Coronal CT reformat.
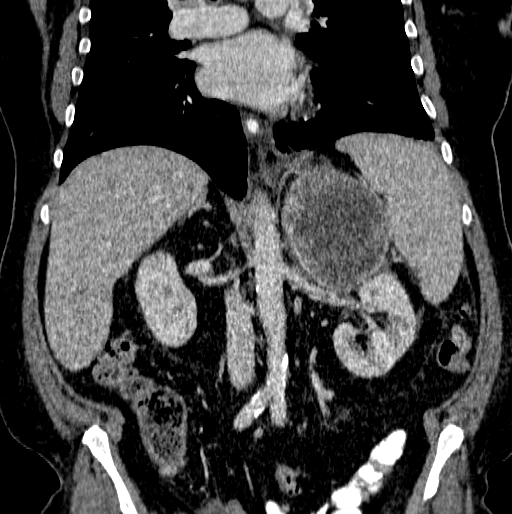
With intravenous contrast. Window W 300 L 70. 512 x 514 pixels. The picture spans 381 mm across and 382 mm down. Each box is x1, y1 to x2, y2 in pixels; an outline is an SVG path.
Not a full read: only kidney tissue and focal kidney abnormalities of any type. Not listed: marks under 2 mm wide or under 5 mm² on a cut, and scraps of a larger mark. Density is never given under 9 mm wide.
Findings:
Right kidney tissue: x1=134 y1=250 x2=198 y2=351. Left kidney tissue: outline M373 276H393L403 286L414 310L415 339L414 343L406 352V354L395 364L386 375H383L377 379H362L358 375H354L351 371H349L340 361L339 356L336 353L335 344L333 342V333L340 323H349L352 325L355 331V344L362 351H365L368 348V343L370 341V333L378 329L383 330L386 327L388 322L387 315L379 310V308L374 304L370 302H361L359 288L366 282L374 280L375 279Z.
95 mm mass next to the left kidney, outline M309 171H339L367 184L379 198L387 218L385 253L371 273L368 280L363 282L360 286L354 288L352 290L353 292H333L331 288L319 286V284L315 280H313L302 270L288 240V233L284 222L285 198L292 185Z; more likely adrenal than renal; average density 30 HU, hypodense to the adjacent parenchyma (120 HU).
The right kidney shows no marked focal lesion here.